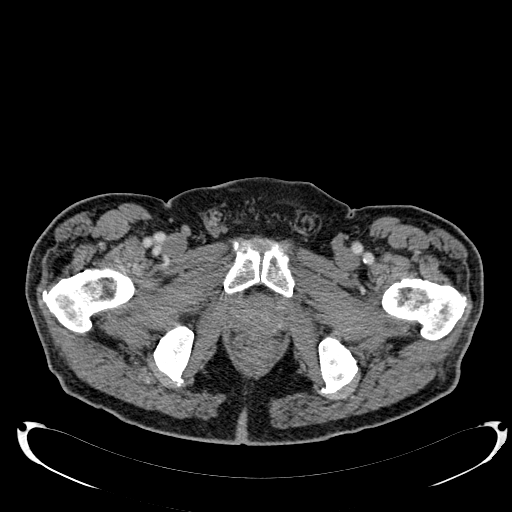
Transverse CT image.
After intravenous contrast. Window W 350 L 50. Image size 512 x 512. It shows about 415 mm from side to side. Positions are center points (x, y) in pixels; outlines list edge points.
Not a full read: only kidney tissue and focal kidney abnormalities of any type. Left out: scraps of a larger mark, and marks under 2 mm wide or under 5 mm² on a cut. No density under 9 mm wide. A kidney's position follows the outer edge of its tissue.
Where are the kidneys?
This slice is roughly 20 cm below the level of the kidneys and shows no kidney.
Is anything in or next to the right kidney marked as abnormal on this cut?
No.
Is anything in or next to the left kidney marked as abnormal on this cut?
No.